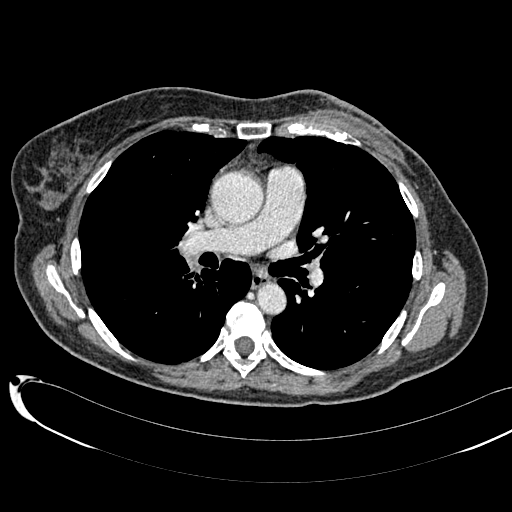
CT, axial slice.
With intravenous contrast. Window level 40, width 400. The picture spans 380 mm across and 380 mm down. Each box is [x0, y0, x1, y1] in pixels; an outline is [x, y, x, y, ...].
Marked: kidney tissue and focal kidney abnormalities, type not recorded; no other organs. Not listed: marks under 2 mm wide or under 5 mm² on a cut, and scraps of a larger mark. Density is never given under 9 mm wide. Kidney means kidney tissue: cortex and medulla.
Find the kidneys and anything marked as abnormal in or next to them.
This slice is about 13 cm above the level of the kidneys and shows no kidney.